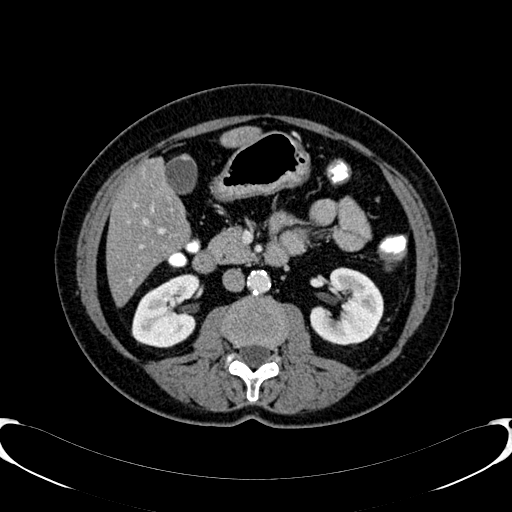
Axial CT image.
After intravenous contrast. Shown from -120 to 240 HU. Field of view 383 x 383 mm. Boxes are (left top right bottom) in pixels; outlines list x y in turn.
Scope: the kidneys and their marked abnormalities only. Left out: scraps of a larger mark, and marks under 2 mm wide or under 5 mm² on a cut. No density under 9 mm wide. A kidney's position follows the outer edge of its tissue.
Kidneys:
The right renal parenchyma is at (130 273 201 350), at the level of its mid portion. Left kidney tissue: (308 265 386 347), cut through its mid portion.
No focal abnormality is marked in either kidney on this image.